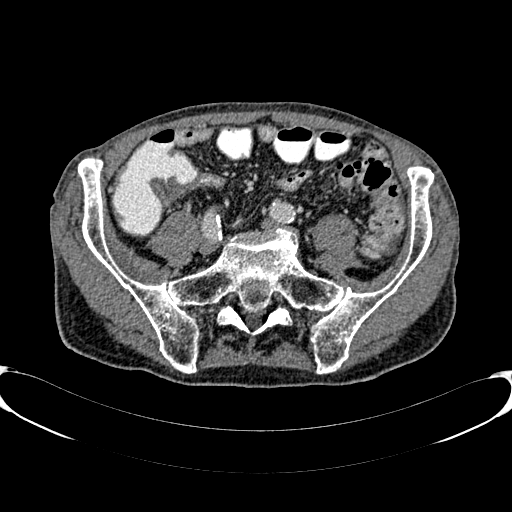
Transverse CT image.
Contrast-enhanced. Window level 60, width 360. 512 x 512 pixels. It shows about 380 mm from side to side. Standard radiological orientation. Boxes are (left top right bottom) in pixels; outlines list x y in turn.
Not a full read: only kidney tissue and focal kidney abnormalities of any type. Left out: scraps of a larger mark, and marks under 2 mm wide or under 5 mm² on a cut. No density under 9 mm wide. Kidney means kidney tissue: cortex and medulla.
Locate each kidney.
The slice lies below the level of the kidneys, by roughly 9 cm; no kidney tissue is cut.
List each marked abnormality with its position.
None.